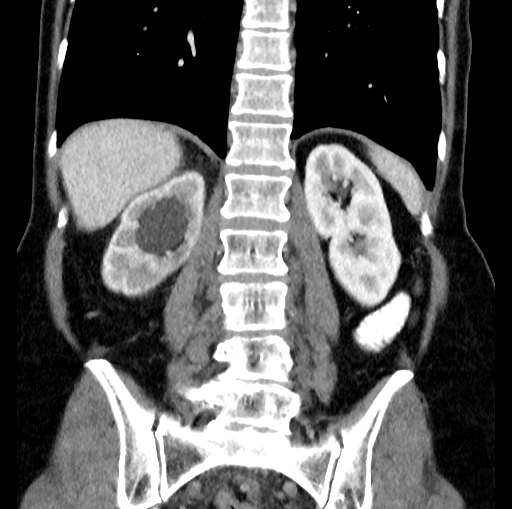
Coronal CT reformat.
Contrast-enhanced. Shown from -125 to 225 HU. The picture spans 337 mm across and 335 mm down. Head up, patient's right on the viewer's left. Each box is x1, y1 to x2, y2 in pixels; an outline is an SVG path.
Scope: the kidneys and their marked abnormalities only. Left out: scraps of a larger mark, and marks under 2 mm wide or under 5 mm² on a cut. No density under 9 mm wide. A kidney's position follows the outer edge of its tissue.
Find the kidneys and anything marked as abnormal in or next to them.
Right kidney x1=100 y1=169 x2=207 y2=299. Left kidney x1=303 y1=142 x2=403 y2=309.
No focal lesion is recorded in either kidney on this cut.